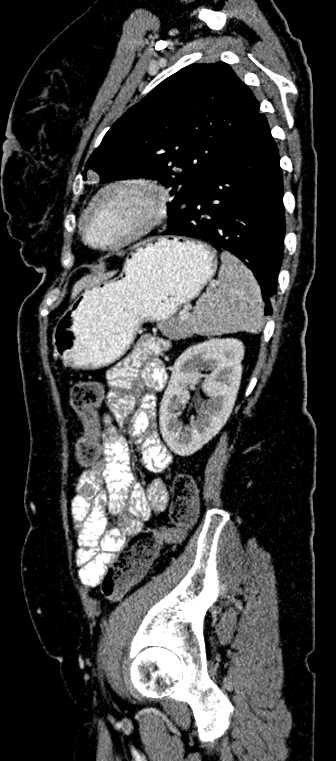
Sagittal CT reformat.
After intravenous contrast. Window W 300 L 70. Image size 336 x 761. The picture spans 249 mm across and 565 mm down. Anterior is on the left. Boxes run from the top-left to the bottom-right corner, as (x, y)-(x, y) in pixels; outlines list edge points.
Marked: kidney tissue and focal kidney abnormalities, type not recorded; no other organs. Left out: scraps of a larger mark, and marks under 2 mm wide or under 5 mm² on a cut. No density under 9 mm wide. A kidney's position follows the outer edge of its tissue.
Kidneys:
Left kidney tissue: (157, 337)-(246, 458).
No focal lesion is recorded in the left kidney on this cut.